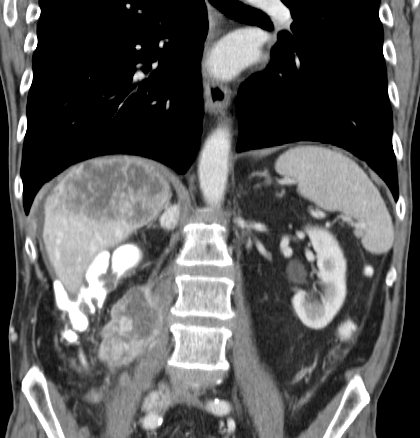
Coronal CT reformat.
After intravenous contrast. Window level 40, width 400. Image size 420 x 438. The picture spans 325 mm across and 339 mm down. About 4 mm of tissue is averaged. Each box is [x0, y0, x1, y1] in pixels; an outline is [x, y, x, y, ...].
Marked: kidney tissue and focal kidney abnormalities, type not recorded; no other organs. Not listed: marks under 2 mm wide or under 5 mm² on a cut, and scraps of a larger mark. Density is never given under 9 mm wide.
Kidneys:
The right kidney is not seen on this cut. Left kidney [291, 225, 349, 332].
No focal abnormality is marked in the left kidney on this image.